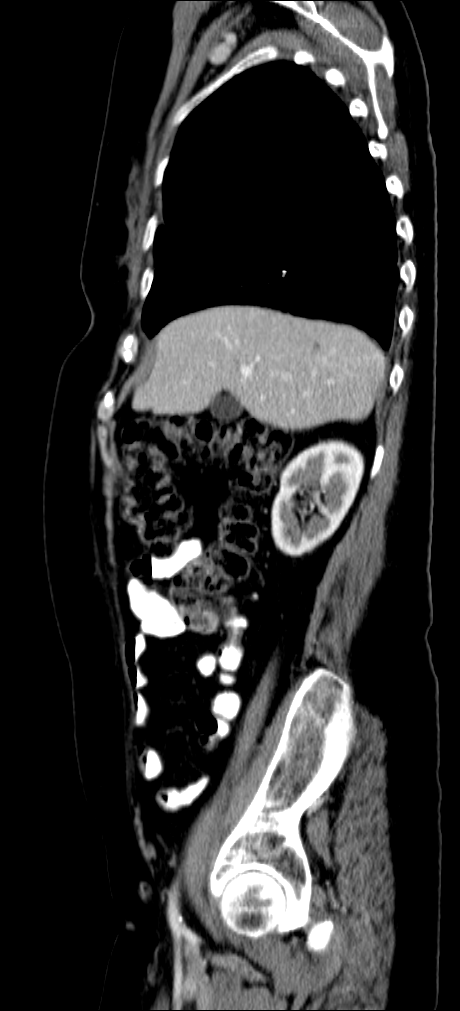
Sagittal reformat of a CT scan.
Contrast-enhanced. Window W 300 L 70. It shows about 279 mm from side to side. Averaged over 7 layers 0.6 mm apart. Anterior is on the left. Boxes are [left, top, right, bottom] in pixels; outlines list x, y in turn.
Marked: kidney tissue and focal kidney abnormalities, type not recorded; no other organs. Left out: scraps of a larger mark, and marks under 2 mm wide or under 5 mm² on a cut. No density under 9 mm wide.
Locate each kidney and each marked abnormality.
Right kidney tissue: [270, 438, 366, 559].
No focal abnormality is recorded in the right kidney on this cut.